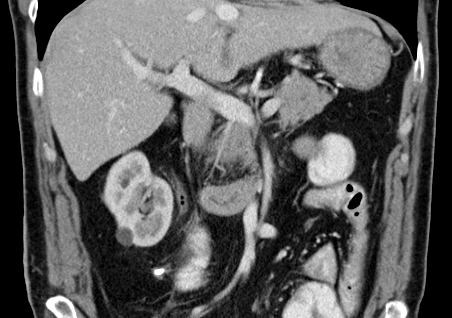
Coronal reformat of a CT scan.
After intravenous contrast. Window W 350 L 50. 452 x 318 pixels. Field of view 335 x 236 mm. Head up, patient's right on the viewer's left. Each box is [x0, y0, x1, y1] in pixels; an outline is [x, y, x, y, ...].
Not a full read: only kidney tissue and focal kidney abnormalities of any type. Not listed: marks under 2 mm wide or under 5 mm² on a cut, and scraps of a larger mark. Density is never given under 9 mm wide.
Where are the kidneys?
Right kidney tissue: outline [137, 150, 141, 151, 148, 160, 152, 175, 156, 179, 160, 179, 168, 183, 173, 195, 172, 217, 168, 231, 159, 243, 151, 247, 137, 246, 134, 244, 133, 235, 128, 228, 118, 228, 117, 221, 106, 205, 103, 198, 106, 179, 114, 163, 125, 154]. The left kidney is not seen on this cut.
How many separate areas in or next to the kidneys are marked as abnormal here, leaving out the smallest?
Two.
Focal lesion of the right kidney, lateral lower pole, 16 x 13 mm, at [114, 226, 135, 248]; attenuation near 10 HU, close to water in density.
8 x 6 mm focal lesion of the right kidney, lateral part, at [119, 178, 131, 190].